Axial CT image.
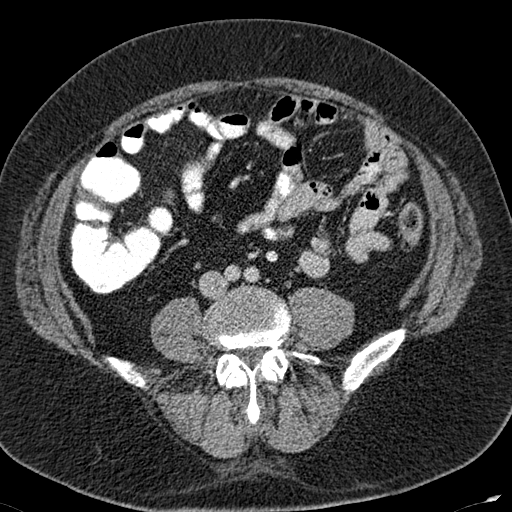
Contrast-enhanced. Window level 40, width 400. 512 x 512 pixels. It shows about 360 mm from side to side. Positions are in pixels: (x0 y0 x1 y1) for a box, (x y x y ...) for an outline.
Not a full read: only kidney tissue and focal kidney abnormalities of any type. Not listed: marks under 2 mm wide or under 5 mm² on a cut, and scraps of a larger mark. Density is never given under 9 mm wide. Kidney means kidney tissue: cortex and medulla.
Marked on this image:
This slice is about 3 cm below the level of the kidneys and shows no kidney.